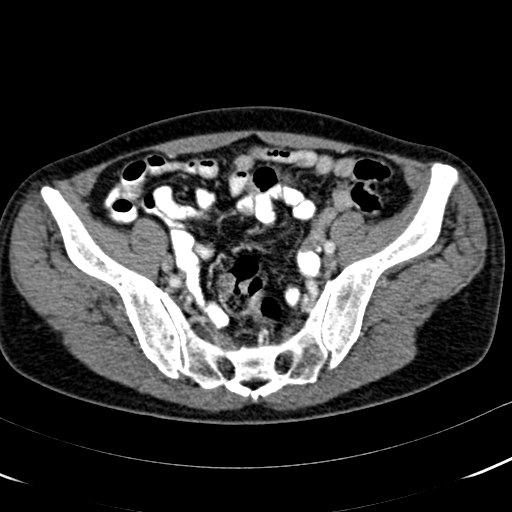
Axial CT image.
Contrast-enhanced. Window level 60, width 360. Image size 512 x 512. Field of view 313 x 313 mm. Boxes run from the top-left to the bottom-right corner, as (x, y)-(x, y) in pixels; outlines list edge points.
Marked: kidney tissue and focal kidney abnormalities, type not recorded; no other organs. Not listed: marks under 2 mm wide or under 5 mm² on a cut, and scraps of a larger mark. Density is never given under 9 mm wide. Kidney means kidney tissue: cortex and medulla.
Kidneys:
No kidney is on this slice, which lies roughly 11 cm below the level of the kidneys.